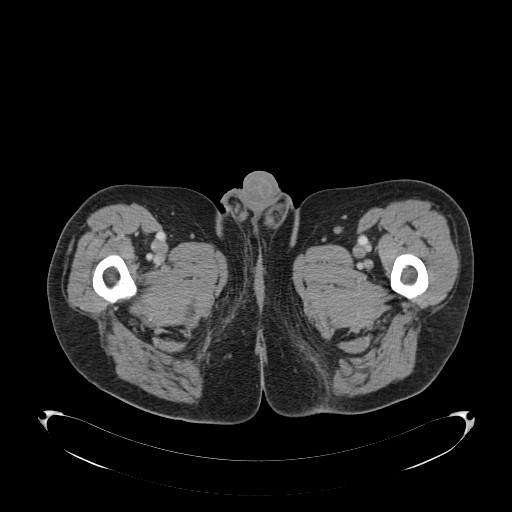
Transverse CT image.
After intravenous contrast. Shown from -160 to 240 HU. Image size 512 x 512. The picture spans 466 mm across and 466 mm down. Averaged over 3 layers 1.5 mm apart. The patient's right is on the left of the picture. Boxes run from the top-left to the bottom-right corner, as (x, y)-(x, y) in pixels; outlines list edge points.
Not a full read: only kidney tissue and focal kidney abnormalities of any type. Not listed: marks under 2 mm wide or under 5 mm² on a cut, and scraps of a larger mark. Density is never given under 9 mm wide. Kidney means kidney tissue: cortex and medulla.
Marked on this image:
This slice is roughly 30 cm below the level of the kidneys and shows no kidney.